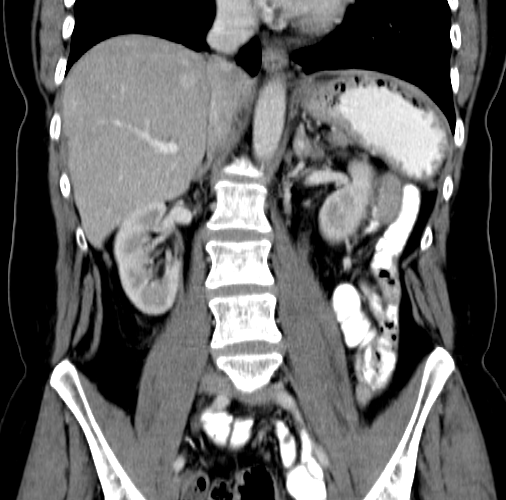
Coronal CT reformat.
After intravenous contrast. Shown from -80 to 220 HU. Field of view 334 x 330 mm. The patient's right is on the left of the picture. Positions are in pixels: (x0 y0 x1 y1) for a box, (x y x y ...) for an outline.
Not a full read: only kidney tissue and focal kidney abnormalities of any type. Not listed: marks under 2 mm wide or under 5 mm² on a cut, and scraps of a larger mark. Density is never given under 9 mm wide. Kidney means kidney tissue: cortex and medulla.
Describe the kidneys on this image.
The right renal parenchyma is at (112 202 183 318). Left kidney tissue: (317 160 374 245).
No focal abnormality is recorded in either kidney on this cut.